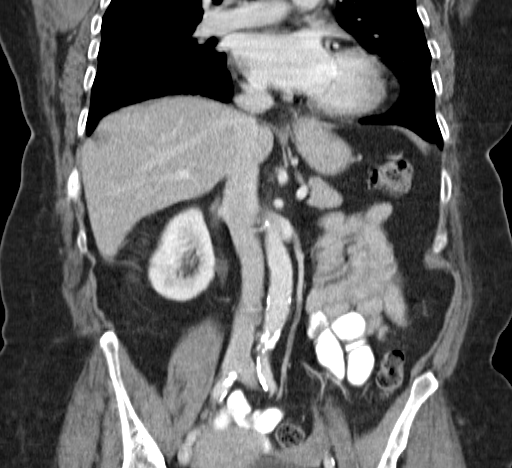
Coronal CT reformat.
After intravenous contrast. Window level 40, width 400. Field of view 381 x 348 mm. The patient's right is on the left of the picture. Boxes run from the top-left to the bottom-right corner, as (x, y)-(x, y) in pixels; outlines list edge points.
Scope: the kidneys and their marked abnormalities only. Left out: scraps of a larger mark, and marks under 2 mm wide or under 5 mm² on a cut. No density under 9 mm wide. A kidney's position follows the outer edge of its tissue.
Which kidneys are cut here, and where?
Right kidney tissue: outline (189, 210) (198, 210) (202, 214) (212, 250) (215, 256) (215, 271) (206, 289) (193, 299) (186, 301) (169, 300) (161, 296) (157, 292) (150, 279) (149, 270) (152, 264) (153, 256) (160, 246) (168, 225) (173, 219). The left kidney is not seen on this cut.
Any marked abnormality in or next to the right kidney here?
No. The right kidney shows no marked abnormality here.
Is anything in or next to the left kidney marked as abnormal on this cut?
No.